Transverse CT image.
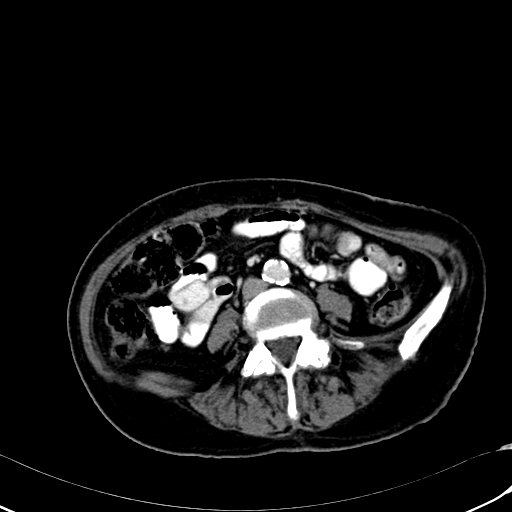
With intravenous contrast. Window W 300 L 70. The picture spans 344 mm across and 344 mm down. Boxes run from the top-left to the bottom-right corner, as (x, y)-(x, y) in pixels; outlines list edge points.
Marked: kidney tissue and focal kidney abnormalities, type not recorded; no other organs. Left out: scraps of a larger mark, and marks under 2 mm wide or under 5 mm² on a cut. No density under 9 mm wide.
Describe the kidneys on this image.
The slice lies below the level of the kidneys, by less than 3 cm; no kidney tissue is cut.